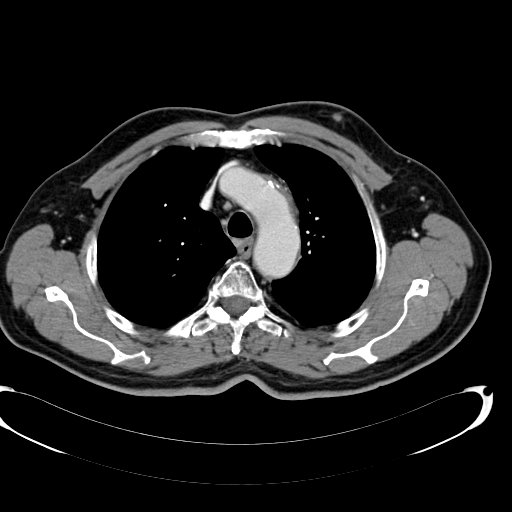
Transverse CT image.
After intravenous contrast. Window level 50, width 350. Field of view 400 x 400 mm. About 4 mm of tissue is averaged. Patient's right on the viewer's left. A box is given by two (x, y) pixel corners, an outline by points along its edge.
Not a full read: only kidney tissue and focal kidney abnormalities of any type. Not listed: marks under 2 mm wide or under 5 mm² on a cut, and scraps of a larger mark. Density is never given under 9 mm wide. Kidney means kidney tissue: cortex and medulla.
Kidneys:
No kidney is on this slice, which lies roughly 23 cm above the level of the kidney.